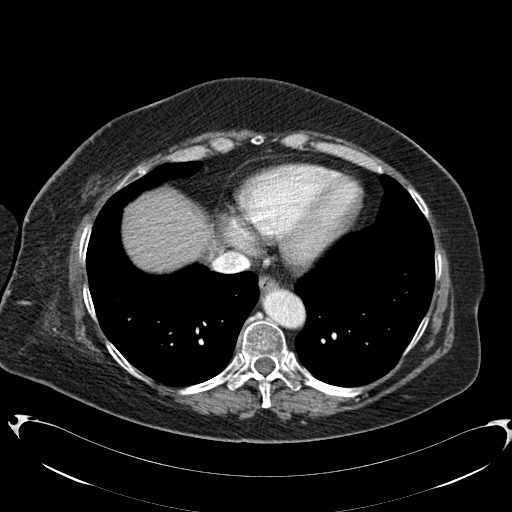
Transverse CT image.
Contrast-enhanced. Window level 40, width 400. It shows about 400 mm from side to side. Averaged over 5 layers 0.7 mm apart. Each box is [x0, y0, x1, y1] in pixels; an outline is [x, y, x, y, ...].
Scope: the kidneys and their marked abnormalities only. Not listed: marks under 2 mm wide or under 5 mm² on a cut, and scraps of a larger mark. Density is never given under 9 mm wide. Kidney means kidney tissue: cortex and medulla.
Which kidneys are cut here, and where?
This slice is about 7 cm above the level of the kidneys and shows no kidney.
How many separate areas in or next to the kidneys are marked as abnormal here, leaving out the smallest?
None.